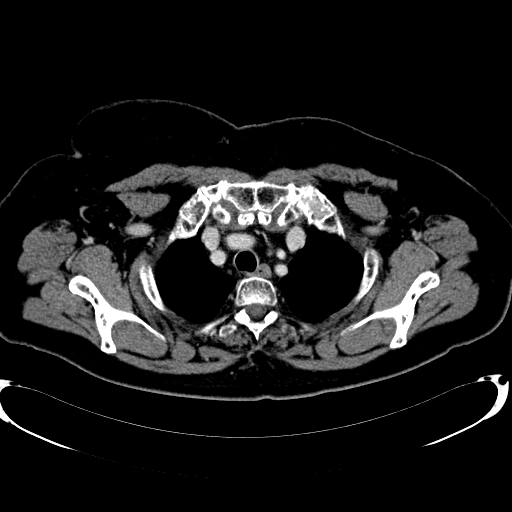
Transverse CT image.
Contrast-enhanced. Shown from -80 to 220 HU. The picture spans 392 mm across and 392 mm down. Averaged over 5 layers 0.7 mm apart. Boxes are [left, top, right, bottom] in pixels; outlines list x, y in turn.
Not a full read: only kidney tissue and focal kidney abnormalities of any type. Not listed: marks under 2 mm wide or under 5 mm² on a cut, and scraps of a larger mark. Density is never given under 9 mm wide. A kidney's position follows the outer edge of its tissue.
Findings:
The slice lies above the level of the kidneys, by roughly 20 cm; no kidney tissue is cut.